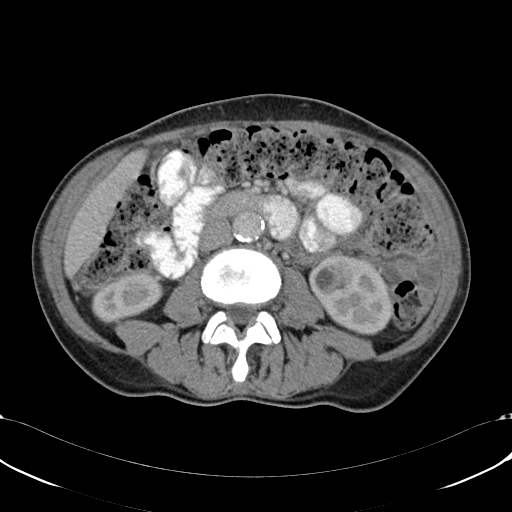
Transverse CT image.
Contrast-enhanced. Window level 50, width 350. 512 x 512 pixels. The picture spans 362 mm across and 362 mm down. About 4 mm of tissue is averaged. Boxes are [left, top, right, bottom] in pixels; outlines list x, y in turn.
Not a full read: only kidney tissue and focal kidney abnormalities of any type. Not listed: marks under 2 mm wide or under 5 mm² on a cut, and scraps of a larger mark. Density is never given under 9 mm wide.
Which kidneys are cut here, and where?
Right kidney tissue: outline [132, 274, 147, 274, 156, 279, 162, 287, 162, 295, 152, 307, 138, 315, 123, 318, 112, 322, 102, 321, 96, 316, 93, 310, 93, 301, 95, 295, 108, 284, 118, 281]; the slice crosses its lower pole. Left kidney tissue: outline [333, 257, 357, 258, 357, 260, 363, 261, 370, 265, 378, 273, 387, 288, 391, 302, 390, 319, 385, 328, 374, 333, 355, 332, 339, 324, 330, 315, 316, 297, 315, 293, 313, 293, 309, 282, 311, 271, 325, 259], cut through its lower pole.
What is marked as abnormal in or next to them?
The left kidney has a lesion of 15 by 12 mm, anteromedial part, at [315, 267, 335, 290]; attenuation near 5 HU, near water density.
The right kidney shows no marked lesion here.